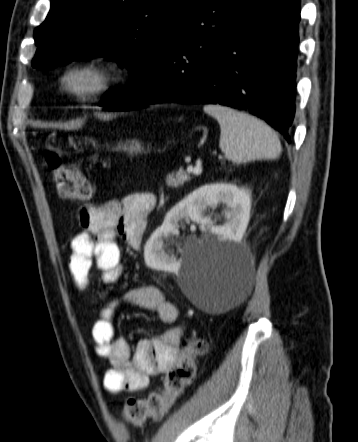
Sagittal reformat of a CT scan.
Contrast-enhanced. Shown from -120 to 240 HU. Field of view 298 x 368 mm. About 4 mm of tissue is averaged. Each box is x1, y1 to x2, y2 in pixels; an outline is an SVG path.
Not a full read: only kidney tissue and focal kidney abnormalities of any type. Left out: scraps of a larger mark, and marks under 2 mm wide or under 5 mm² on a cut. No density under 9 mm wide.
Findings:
Left kidney tissue: outline M209 183L236 184L239 187L248 189L251 192L250 216L248 226L244 234L243 242L235 243L231 240H217L214 234L208 232L211 227L218 225L222 221L229 210L224 204L221 203L210 205L206 208L204 217L199 222H193L188 218L180 220L176 227L164 241V247L176 258L181 259L178 275L177 276L170 272H165L161 270H153L148 265H146L144 258V247L149 238L160 226L164 218L174 205L177 204L195 189Z.
Focal abnormality of the left kidney, 73 by 68 mm, outline M207 232L215 234V237L218 240H232L237 243H241L246 240V244L250 246L251 251L256 255L255 283L254 289L250 296L241 306L218 316L206 314L196 308L179 289L177 281L182 247L185 243L183 240L189 234H193L199 238L201 235Z; mean about 5 HU, close to water in density.